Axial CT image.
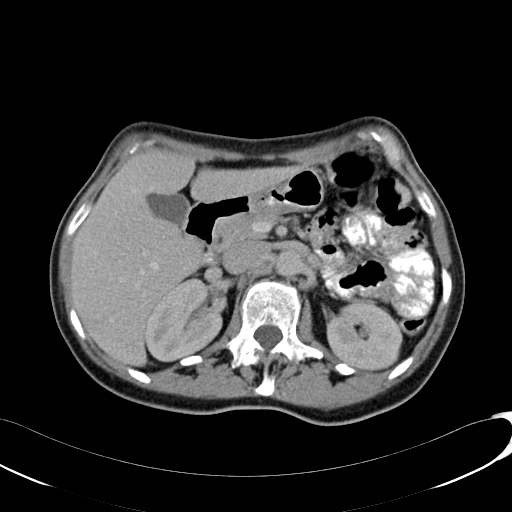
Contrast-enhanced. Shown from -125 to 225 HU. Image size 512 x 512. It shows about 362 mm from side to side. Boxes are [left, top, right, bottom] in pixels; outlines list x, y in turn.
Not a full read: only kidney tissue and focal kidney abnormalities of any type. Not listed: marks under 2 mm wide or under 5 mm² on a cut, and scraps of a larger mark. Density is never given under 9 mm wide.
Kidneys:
The right renal parenchyma is at [145, 277, 224, 364], cut through its interpolar region. The left renal parenchyma is at [325, 301, 403, 372].
No focal abnormality is marked in either kidney on this image.